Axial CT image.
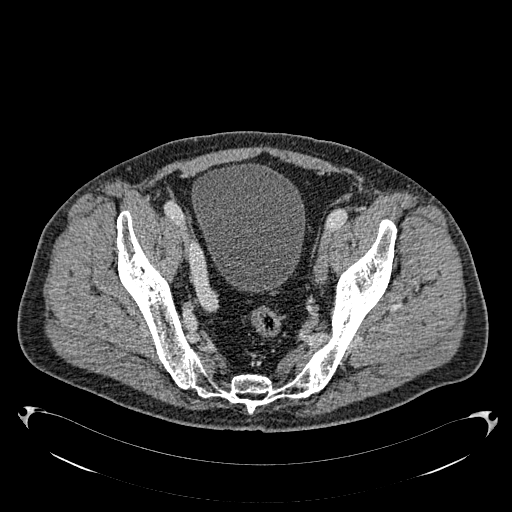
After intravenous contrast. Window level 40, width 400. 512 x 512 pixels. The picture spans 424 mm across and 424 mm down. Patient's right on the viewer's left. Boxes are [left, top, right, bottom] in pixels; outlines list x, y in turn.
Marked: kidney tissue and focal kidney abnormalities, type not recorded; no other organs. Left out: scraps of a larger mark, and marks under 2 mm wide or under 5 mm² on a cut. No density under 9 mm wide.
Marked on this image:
This slice is about 12 cm below the level of the kidney and shows no kidney.